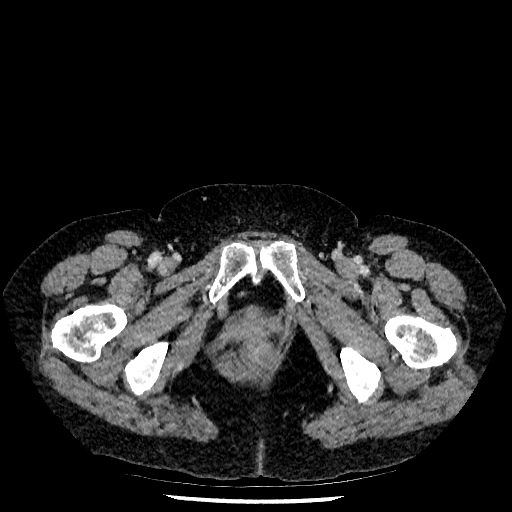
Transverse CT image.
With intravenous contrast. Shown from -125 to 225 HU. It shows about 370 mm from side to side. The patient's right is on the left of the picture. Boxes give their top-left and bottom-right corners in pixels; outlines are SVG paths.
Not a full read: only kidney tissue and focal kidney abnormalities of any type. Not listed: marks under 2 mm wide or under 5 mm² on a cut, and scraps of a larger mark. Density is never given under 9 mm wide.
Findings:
The slice lies below the level of the kidneys, by about 17 cm; no kidney tissue is cut.